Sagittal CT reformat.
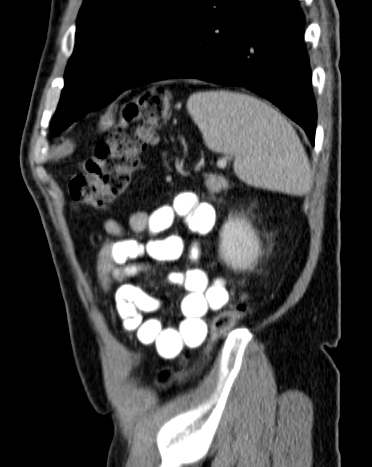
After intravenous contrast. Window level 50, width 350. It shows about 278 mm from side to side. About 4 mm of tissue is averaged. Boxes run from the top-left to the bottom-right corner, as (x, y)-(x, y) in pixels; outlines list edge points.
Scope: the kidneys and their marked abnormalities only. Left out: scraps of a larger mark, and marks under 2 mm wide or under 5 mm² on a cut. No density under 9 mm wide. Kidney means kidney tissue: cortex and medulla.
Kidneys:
Left kidney tissue: outline (231, 217) (235, 217) (237, 220) (245, 221) (251, 224) (253, 233) (257, 238) (261, 250) (258, 257) (246, 271) (239, 271) (226, 265) (223, 260) (223, 256) (220, 252) (220, 233) (224, 223).
No focal abnormality is marked in the left kidney on this image.